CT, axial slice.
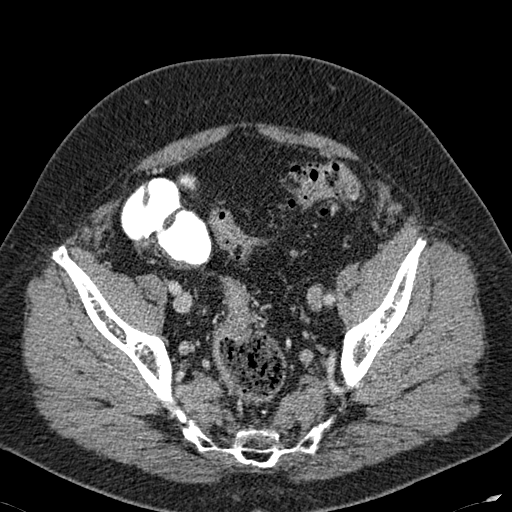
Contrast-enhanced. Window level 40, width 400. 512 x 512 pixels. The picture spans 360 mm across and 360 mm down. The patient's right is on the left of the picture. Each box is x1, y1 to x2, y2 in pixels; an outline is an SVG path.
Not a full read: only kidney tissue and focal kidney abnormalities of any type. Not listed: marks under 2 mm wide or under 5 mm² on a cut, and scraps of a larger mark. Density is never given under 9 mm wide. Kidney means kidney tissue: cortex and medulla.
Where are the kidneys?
No kidney is on this slice, which lies about 12 cm below the level of the kidneys.
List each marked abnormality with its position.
None.